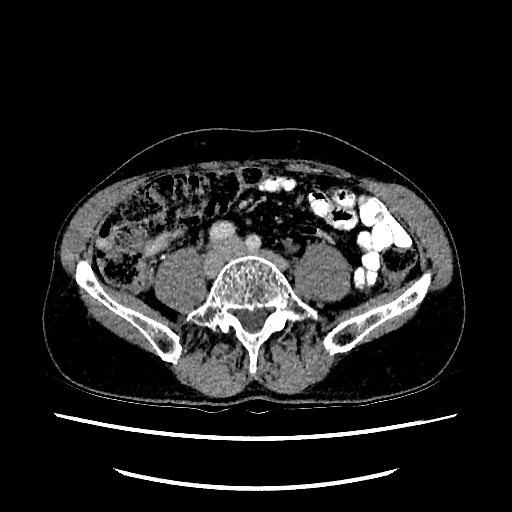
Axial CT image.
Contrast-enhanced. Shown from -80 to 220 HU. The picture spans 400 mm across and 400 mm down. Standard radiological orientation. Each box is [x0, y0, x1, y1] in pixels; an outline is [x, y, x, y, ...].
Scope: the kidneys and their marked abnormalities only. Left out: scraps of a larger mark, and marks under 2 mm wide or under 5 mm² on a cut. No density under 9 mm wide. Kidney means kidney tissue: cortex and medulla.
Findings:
No kidney is on this slice, which lies roughly 5 cm below the level of the kidneys.